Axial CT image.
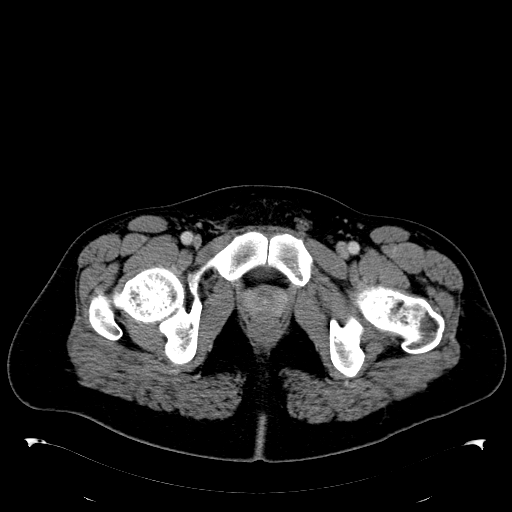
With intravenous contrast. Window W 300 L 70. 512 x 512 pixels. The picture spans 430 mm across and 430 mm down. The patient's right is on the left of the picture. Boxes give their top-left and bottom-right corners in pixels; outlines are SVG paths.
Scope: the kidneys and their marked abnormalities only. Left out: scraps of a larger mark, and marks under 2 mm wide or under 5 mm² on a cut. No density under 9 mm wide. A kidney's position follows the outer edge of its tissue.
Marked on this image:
No kidney is on this slice, which lies roughly 23 cm below the level of the kidneys.